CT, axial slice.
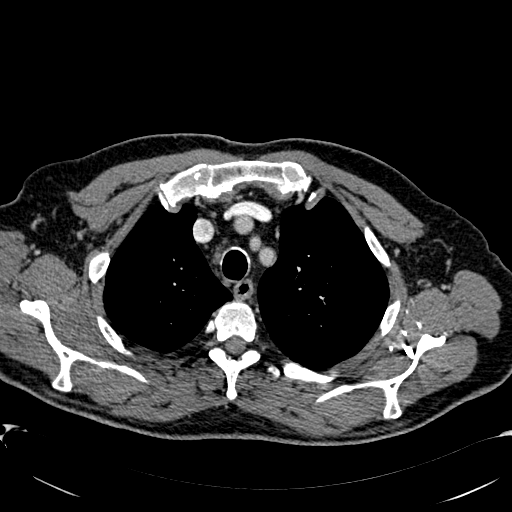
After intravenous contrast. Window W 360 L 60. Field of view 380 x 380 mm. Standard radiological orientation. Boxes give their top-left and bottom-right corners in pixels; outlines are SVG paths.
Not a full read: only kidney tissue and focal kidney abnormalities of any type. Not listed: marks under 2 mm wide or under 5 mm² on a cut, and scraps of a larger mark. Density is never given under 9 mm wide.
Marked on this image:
This slice is about 24 cm above the level of the kidney and shows no kidney.